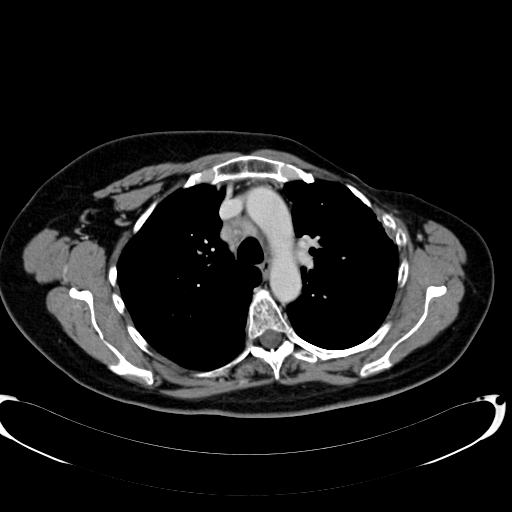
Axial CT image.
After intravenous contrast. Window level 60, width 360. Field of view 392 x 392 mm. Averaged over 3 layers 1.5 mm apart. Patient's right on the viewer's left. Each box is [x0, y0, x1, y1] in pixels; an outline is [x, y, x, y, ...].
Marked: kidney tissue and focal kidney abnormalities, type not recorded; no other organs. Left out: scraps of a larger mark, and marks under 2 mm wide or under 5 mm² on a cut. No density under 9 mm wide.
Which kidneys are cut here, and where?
This slice is about 19 cm above the level of the kidneys and shows no kidney.
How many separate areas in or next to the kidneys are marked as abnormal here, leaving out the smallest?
None.